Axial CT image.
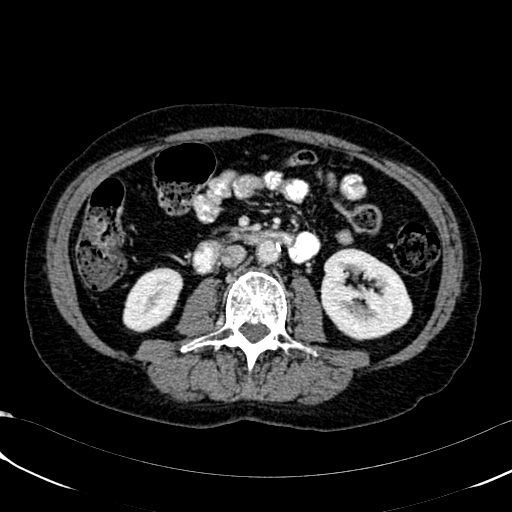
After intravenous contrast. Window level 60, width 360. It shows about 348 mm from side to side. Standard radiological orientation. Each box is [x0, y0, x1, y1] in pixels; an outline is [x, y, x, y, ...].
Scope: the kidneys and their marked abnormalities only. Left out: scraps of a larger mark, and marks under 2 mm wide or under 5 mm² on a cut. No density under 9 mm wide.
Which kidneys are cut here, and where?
Right kidney tissue: outline [158, 269, 170, 269, 181, 276, 183, 285, 178, 294, 177, 305, 170, 315, 161, 324, 152, 329, 142, 331, 132, 330, 126, 326, 123, 321, 123, 313, 127, 296, 134, 285, 144, 275]; the slice crosses its lower pole. Left kidney tissue: outline [350, 248, 358, 249, 360, 251, 370, 254, 382, 264, 391, 269, 398, 276, 403, 285, 405, 285, 405, 289, 412, 303, 412, 317, 410, 315, 400, 327, 378, 337, 355, 338, 343, 332, 325, 310, 321, 299, 322, 281, 325, 277, 325, 262, 326, 263, 328, 261, 328, 258, 330, 260, 335, 254, 338, 253, 338, 251].
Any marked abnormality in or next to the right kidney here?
No. No focal lesion is recorded in the right kidney on this cut.
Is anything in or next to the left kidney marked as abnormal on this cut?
No. No focal abnormality is marked in the left kidney on this image.